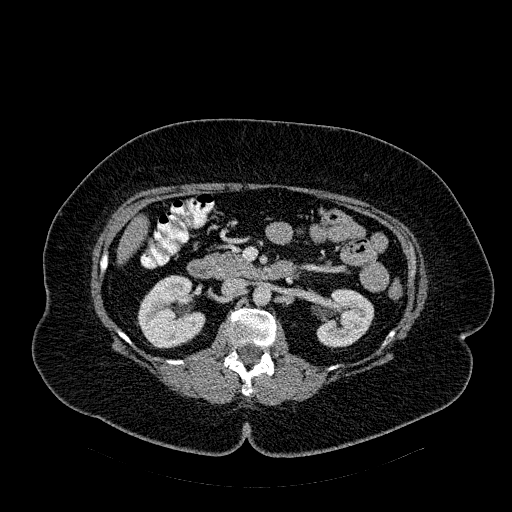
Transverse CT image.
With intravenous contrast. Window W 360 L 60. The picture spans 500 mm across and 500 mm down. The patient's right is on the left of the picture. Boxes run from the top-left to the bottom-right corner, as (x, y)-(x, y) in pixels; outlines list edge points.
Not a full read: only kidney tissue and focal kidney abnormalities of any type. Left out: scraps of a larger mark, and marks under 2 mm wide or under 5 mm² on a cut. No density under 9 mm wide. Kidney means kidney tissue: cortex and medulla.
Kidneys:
The right renal parenchyma is at (136, 274)-(207, 349); the slice crosses its mid portion. The left renal parenchyma is at (316, 287)-(376, 348), at the level of its mid portion.
No focal abnormality is recorded in either kidney on this cut.